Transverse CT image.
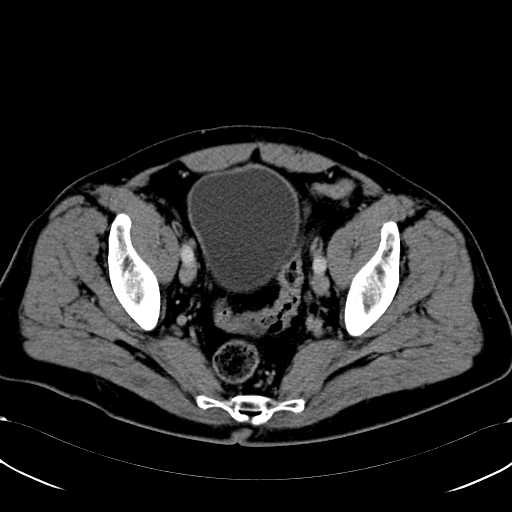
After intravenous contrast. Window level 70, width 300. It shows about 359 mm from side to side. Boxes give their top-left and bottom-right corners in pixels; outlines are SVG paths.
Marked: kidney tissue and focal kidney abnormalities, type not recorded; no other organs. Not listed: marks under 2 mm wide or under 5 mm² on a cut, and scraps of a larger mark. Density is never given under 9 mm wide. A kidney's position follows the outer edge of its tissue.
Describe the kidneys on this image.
The slice lies below the level of the kidneys, by roughly 11 cm; no kidney tissue is cut.